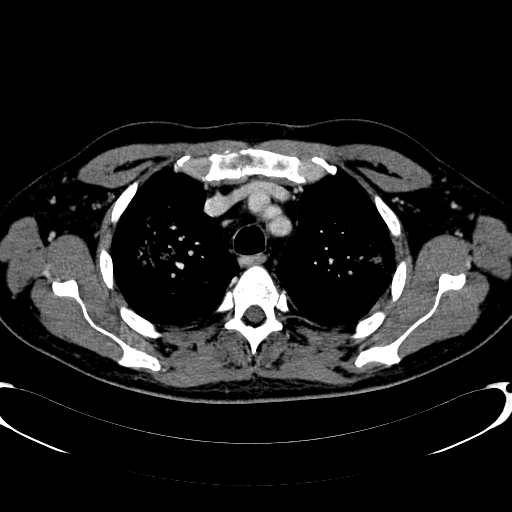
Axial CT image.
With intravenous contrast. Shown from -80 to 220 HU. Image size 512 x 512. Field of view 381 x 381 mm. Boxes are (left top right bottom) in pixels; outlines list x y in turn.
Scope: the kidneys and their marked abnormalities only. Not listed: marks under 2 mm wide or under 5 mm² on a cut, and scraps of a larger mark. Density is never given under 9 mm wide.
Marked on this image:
No kidney is on this slice, which lies roughly 18 cm above the level of the kidneys.